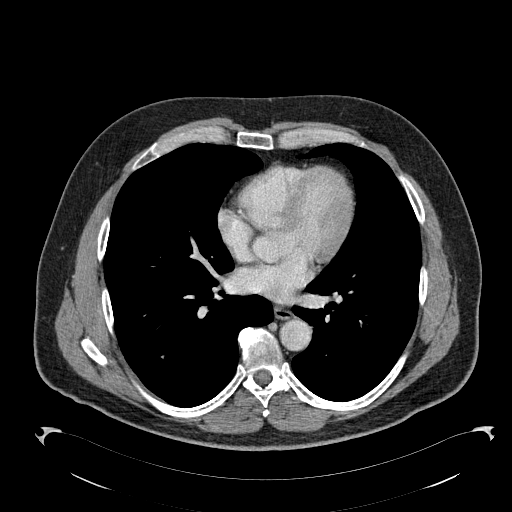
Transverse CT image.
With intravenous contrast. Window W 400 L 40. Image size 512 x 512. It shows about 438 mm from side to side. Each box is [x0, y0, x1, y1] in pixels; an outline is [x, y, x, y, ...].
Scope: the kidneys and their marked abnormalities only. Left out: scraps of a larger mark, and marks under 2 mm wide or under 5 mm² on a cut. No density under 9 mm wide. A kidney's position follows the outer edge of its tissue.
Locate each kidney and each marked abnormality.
This slice is about 12 cm above the level of the kidneys and shows no kidney.